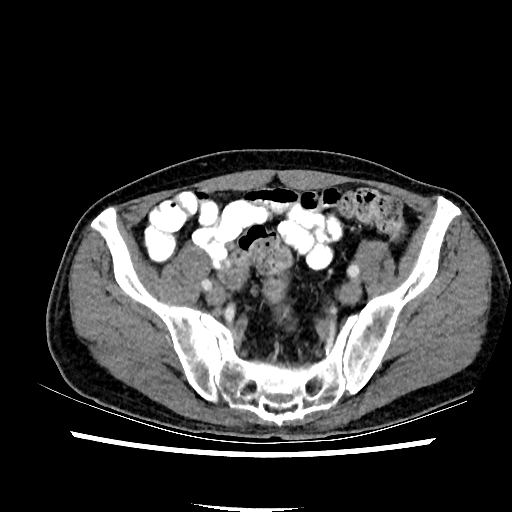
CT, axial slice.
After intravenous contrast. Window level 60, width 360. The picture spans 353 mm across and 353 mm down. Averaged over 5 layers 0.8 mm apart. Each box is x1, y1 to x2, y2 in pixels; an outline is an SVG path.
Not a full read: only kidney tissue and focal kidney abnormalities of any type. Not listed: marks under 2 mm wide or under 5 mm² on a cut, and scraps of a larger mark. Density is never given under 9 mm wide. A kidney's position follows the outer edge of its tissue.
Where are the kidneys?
This slice is roughly 11 cm below the level of the kidneys and shows no kidney.
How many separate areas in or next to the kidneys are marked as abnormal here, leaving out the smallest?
None.